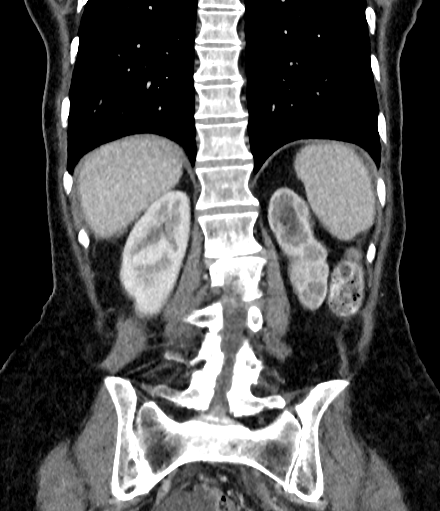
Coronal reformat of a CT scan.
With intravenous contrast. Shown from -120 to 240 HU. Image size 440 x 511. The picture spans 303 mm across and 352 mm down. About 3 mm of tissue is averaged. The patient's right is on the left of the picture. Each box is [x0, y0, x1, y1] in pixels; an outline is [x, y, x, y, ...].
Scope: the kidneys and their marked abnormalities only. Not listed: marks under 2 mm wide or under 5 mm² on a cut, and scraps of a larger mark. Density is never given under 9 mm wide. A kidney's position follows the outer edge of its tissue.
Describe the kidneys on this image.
Right kidney tissue: outline [172, 190, 183, 191, 190, 203, 190, 227, 188, 232, 188, 240, 186, 244, 186, 252, 174, 282, 174, 285, 166, 296, 159, 310, 156, 312, 140, 311, 137, 308, 130, 291, 122, 285, 122, 263, 124, 258, 124, 251, 132, 230, 145, 211, 156, 201]. Left kidney tissue: outline [281, 188, 291, 189, 301, 198, 308, 212, 308, 221, 313, 237, 321, 245, 326, 253, 326, 264, 329, 270, 327, 291, 324, 299, 320, 305, 315, 309, 306, 307, 303, 304, 302, 299, 298, 293, 298, 289, 292, 282, 293, 276, 290, 271, 294, 266, 294, 258, 288, 255, 281, 248, 274, 231, 270, 227, 268, 219, 268, 207, 274, 194].
No focal abnormality is marked in either kidney on this image.